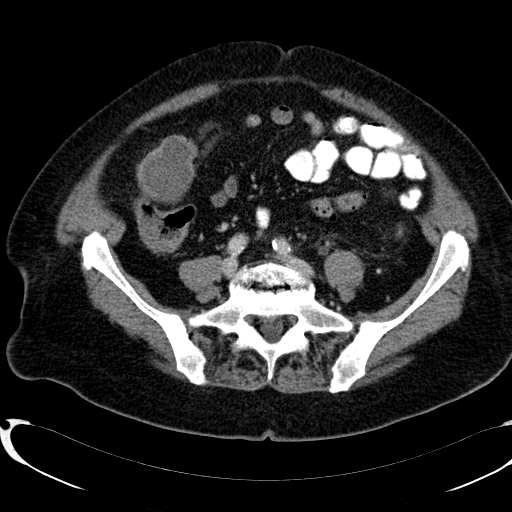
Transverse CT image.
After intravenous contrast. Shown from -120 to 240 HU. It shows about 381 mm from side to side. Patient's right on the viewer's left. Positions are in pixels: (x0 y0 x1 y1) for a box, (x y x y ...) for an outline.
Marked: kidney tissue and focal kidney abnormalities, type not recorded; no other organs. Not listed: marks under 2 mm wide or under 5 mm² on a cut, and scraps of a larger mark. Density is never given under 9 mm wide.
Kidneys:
This slice is about 3 cm below the level of the kidneys and shows no kidney.